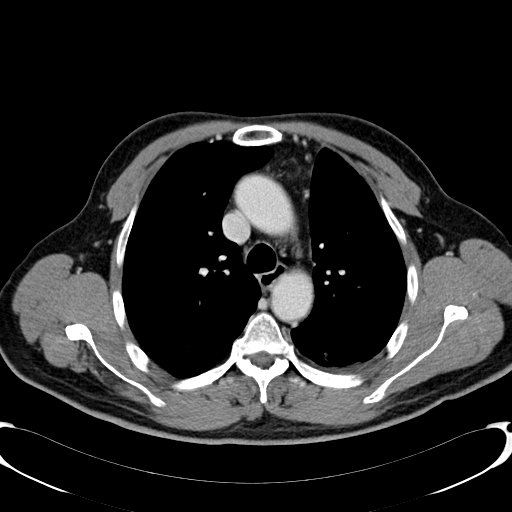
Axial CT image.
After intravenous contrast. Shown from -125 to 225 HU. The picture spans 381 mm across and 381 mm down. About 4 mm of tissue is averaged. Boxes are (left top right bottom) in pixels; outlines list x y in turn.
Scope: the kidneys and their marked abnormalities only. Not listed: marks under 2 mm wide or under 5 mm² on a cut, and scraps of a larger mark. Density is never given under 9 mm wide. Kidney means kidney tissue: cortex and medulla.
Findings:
The slice lies above the level of the kidneys, by about 20 cm; no kidney tissue is cut.